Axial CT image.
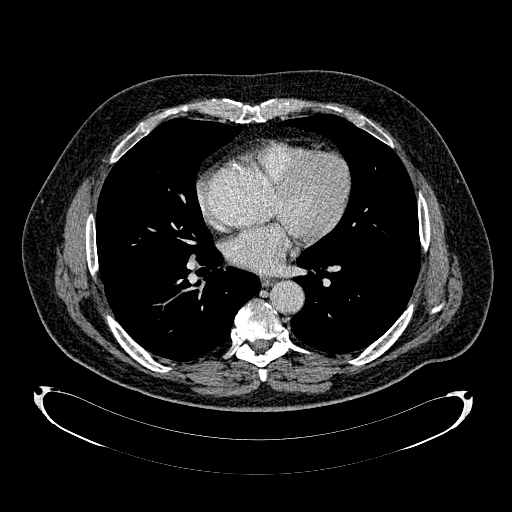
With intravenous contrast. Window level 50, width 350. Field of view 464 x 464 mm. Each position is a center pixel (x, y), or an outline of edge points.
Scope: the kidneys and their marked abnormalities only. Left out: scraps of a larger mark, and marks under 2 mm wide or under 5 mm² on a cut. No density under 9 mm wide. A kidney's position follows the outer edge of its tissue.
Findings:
The slice lies above the level of the kidneys, by roughly 12 cm; no kidney tissue is cut.